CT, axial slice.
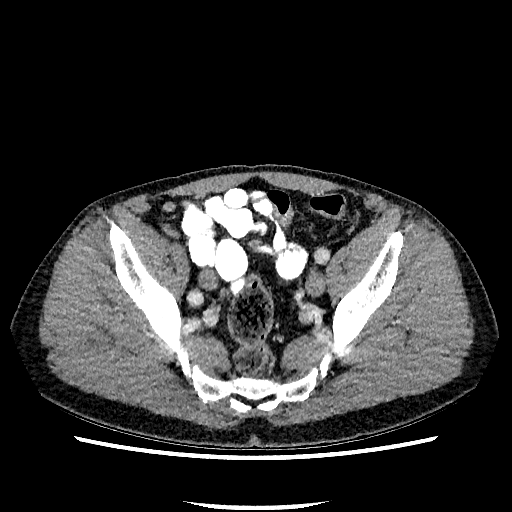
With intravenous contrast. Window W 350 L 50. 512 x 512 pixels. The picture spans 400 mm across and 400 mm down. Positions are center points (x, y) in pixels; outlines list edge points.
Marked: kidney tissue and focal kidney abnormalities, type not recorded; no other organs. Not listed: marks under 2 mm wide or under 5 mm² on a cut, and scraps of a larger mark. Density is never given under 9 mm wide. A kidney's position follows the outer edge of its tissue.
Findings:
This slice is about 14 cm below the level of the kidneys and shows no kidney.